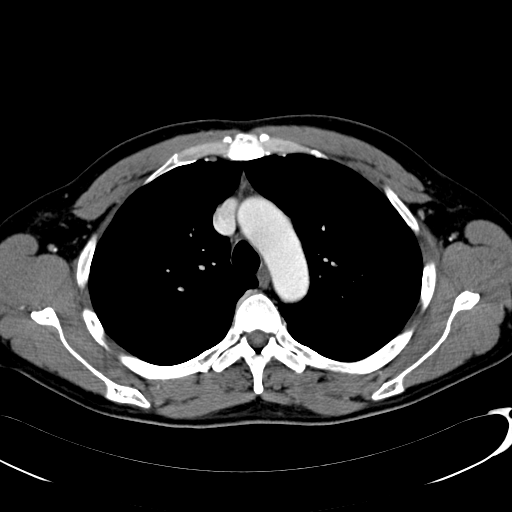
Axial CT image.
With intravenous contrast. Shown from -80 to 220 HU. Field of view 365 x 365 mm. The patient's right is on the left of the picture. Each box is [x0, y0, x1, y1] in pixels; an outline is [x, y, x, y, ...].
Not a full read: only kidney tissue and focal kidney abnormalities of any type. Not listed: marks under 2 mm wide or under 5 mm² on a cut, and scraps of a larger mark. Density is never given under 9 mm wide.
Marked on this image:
This slice is about 21 cm above the level of the kidneys and shows no kidney.